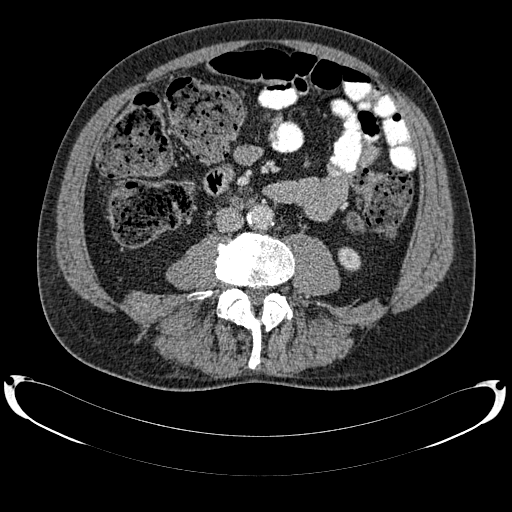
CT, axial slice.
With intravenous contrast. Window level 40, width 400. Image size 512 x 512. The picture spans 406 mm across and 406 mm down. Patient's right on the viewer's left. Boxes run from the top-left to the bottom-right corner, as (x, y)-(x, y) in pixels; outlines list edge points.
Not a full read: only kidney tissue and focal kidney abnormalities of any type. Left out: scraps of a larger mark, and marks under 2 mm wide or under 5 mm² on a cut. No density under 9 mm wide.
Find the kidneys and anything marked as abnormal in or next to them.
The right kidney ends at about this level. Left kidney tissue: outline (342, 248) (352, 249) (359, 254) (360, 256) (360, 268) (359, 270) (349, 270) (342, 265) (339, 259) (339, 251); the slice crosses its lower pole.
No abnormality is recorded in the left kidney on this cut.